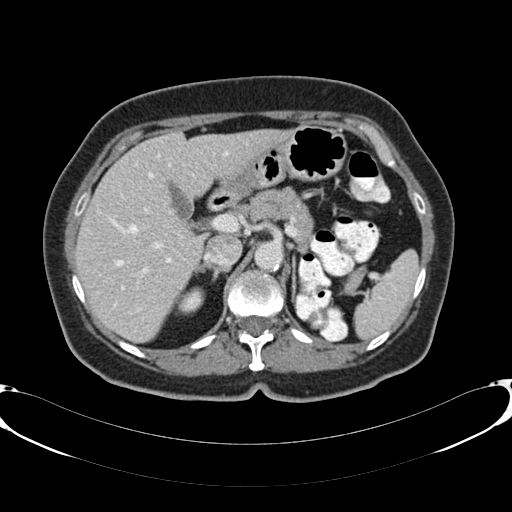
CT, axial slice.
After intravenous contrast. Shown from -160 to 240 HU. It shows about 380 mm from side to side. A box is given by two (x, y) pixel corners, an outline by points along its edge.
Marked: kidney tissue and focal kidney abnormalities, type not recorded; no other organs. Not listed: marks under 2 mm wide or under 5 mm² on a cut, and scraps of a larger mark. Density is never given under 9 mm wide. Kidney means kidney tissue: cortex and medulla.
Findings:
The right renal parenchyma is at (178, 289)-(205, 313), cut through its upper pole. No left kidney on this image.
The right kidney shows no marked focal abnormality here.